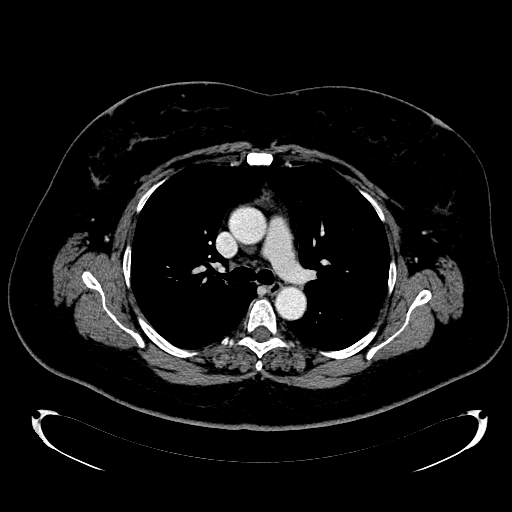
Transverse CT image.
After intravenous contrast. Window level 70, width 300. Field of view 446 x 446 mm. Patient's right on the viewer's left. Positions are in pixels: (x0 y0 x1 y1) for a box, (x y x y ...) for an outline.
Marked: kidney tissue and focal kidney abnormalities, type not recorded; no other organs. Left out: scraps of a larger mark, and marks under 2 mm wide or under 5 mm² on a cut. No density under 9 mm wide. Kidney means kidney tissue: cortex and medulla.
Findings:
This slice is roughly 18 cm above the level of the kidneys and shows no kidney.